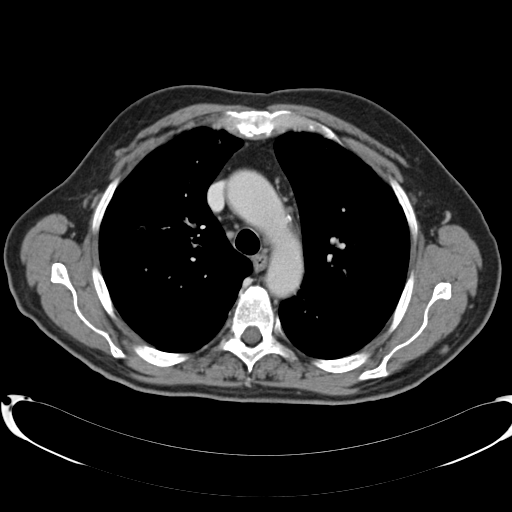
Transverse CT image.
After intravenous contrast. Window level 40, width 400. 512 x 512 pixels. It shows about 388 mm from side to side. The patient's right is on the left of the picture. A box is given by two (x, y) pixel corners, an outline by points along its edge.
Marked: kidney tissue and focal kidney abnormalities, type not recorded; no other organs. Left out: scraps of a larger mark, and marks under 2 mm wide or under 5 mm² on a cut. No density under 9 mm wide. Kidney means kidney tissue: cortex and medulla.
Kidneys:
This slice is about 21 cm above the level of the kidneys and shows no kidney.